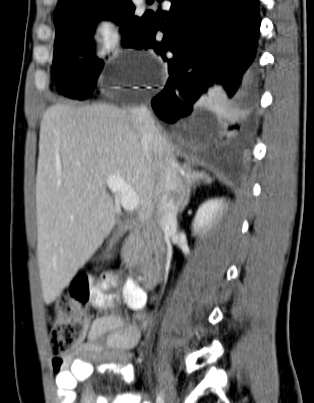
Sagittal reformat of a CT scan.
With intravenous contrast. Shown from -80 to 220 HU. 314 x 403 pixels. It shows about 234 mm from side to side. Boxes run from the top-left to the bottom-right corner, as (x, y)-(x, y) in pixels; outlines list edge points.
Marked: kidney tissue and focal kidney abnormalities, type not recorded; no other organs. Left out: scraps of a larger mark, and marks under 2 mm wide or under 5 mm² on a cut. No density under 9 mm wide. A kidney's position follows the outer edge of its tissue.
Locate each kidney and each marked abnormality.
Right kidney (191, 196)-(227, 234).
No focal abnormality is marked in the right kidney on this image.